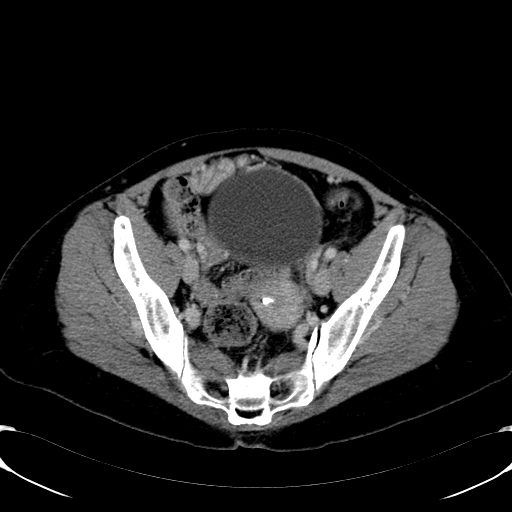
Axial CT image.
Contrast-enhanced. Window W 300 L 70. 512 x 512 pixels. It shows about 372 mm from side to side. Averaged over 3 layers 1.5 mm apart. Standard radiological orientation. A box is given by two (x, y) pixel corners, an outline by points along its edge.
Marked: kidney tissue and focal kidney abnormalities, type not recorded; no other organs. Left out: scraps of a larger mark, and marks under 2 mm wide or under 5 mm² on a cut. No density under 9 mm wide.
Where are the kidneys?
The slice lies below the level of the kidneys, by about 9 cm; no kidney tissue is cut.
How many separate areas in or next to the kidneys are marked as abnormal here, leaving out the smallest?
None.